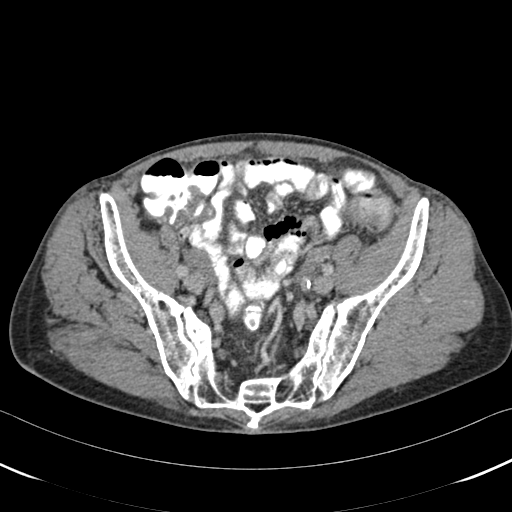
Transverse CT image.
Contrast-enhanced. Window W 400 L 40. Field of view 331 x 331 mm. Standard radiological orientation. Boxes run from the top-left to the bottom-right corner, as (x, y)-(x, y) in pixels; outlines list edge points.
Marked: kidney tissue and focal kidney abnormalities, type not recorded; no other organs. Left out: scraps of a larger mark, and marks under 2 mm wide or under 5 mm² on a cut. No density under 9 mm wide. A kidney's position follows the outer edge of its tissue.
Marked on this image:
The slice lies below the level of the kidneys, by roughly 4 cm; no kidney tissue is cut.